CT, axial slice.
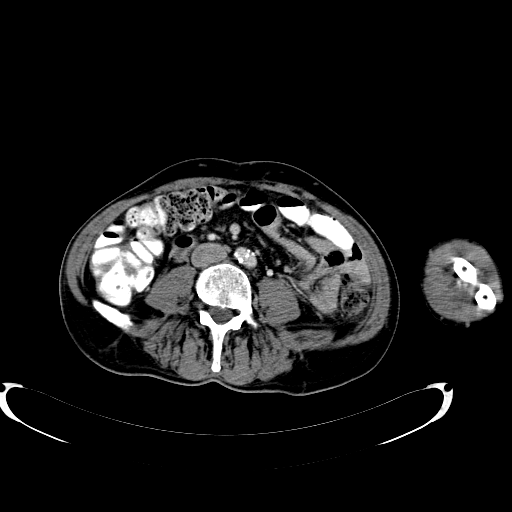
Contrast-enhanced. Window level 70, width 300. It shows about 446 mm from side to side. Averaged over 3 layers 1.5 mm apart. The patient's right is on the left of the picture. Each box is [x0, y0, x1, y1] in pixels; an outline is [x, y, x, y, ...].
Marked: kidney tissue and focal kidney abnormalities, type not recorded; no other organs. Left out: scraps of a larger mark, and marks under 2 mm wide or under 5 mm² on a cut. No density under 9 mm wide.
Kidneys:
This slice is less than 3 cm below the level of the kidneys and shows no kidney.